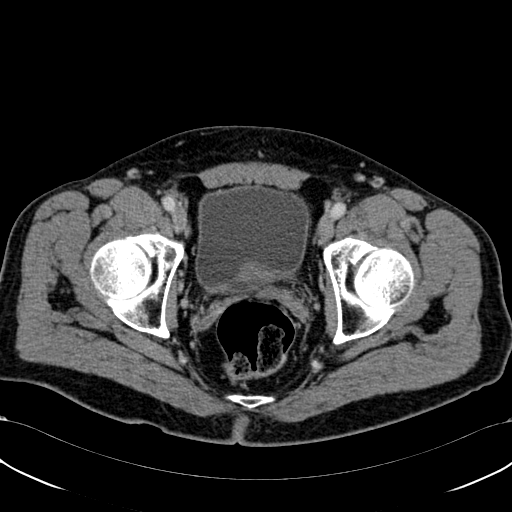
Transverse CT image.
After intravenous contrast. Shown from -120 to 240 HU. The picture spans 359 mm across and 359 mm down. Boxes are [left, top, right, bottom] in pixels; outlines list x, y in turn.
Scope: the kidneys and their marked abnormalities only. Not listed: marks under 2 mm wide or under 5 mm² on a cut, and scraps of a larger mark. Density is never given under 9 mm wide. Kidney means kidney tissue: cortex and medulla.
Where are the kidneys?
No kidney is on this slice, which lies roughly 14 cm below the level of the kidneys.
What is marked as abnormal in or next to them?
None.